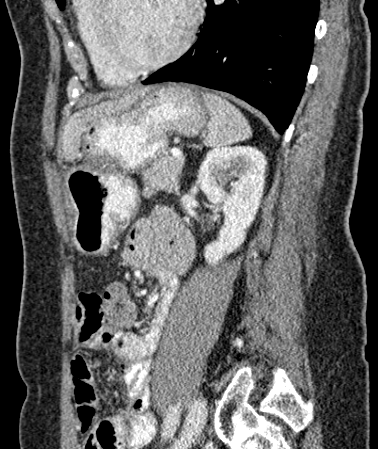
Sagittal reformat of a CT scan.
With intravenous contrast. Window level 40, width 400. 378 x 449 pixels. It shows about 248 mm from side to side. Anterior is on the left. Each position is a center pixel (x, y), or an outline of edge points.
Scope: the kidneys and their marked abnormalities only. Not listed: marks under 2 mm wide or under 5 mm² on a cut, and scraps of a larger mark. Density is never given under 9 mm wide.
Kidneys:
Left kidney tissue: outline (228, 146) (251, 146) (263, 153) (265, 163) (267, 166) (263, 176) (265, 187) (257, 209) (257, 213) (251, 224) (246, 228) (244, 240) (231, 253) (225, 256) (221, 256) (221, 261) (213, 263) (209, 261) (206, 257) (205, 250) (212, 242) (218, 238) (225, 223) (225, 215) (223, 211) (215, 203) (207, 198) (200, 188) (197, 178) (199, 175) (200, 167) (208, 153) (217, 147).
No focal abnormality is marked in the left kidney on this image.